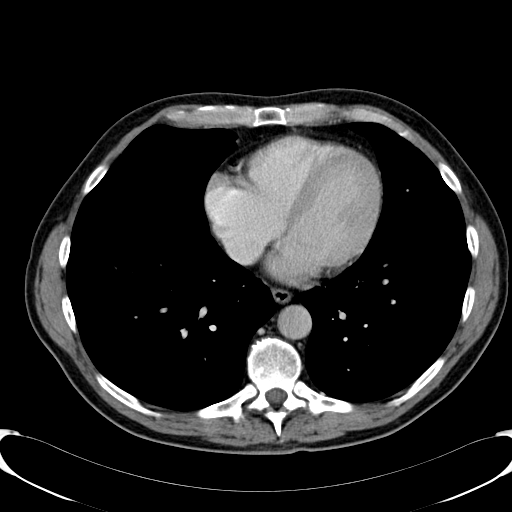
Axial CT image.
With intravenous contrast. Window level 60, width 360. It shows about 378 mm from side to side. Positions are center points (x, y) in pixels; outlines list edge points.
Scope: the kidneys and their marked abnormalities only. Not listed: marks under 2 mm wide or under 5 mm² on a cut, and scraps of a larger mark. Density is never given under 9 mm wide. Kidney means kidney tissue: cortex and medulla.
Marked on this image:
No kidney is on this slice, which lies roughly 9 cm above the level of the kidney.